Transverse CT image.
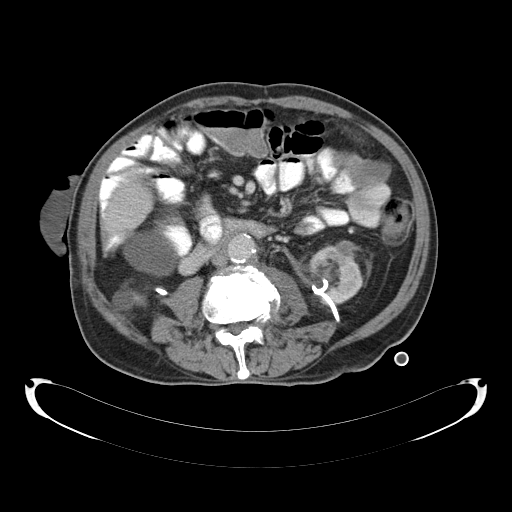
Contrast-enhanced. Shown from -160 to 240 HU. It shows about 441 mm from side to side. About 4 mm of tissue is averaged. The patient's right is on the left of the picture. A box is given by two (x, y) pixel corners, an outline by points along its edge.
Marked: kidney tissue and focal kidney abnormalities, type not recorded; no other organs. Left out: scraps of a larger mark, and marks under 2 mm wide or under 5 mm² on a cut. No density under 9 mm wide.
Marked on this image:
The right renal parenchyma is at (126, 288)-(147, 307). Left kidney tissue: outline (335, 244) (337, 251) (341, 255) (344, 257) (354, 257) (355, 259) (356, 258) (355, 261) (361, 269) (362, 288) (354, 297) (341, 303) (338, 306) (324, 306) (321, 303) (321, 296) (339, 284) (338, 266) (334, 262) (327, 261) (318, 269) (312, 270) (310, 267) (310, 259) (315, 252) (326, 246).
- Lesion of the right kidney, 25 mm, at (111, 282)-(135, 313); average density 5 HU, near water density.
- Lesion of the right kidney, 50 mm, outline (151, 229) (157, 229) (165, 232) (175, 244) (178, 250) (180, 257) (179, 264) (173, 274) (169, 276) (154, 275) (134, 268) (126, 261) (122, 251) (123, 245) (136, 235) (144, 233); separate from the kidney tissue on this cut, joined to it elsewhere; average density 15 HU.
- Lesion of the left kidney, at (301, 263)-(310, 274); seen only at its margin on this cut.
- The left kidney has a lesion of 18 mm, anterior part, at (335, 239)-(356, 258); average density 40 HU, hypodense to the adjacent parenchyma (80 HU).